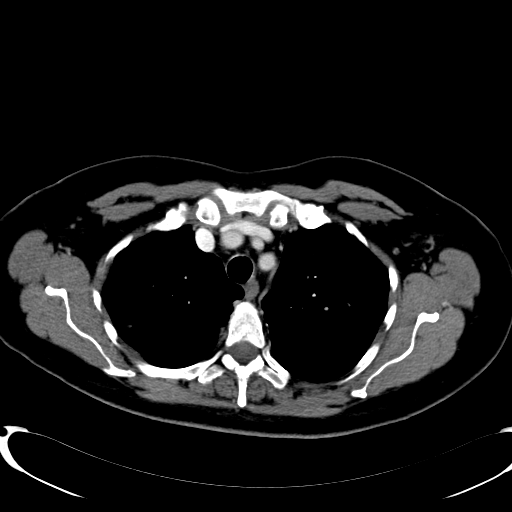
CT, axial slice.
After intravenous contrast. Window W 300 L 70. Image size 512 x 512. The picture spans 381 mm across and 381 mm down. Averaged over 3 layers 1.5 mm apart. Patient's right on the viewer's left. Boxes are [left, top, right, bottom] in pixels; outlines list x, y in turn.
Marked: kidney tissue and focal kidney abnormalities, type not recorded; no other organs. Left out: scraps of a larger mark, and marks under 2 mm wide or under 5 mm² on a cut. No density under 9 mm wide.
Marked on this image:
This slice is about 20 cm above the level of the kidneys and shows no kidney.